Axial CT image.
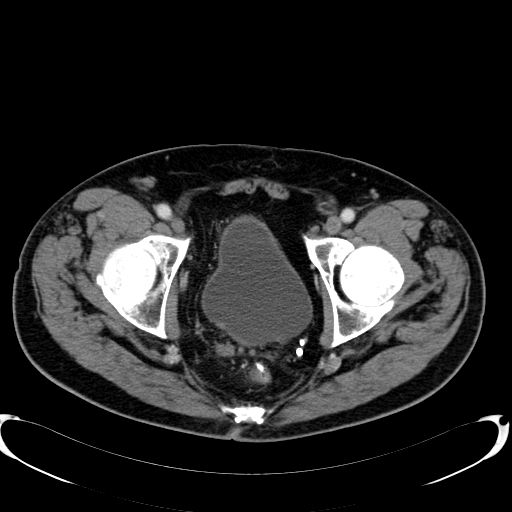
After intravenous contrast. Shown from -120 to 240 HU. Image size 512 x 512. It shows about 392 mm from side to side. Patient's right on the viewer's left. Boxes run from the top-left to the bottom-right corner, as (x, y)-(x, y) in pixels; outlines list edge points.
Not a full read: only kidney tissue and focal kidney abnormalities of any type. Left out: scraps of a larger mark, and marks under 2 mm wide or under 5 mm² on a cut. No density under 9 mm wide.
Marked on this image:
The slice lies below the level of the kidneys, by about 13 cm; no kidney tissue is cut.